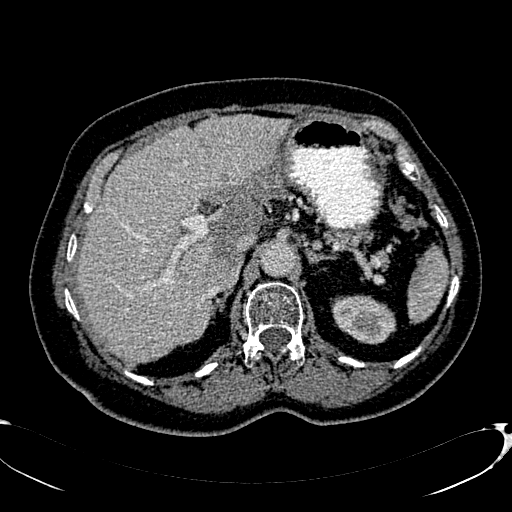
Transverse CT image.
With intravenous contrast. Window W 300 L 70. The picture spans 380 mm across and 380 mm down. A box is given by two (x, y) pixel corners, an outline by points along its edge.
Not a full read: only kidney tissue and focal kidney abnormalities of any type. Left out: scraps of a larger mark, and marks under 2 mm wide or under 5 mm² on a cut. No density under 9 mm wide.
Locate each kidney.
The right kidney is not seen on this cut. Left kidney tissue: (332, 295)-(398, 346), at the level of its upper pole.
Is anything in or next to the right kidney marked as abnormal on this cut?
No.
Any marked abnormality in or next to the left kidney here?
No. No focal abnormality is marked in the left kidney on this image.